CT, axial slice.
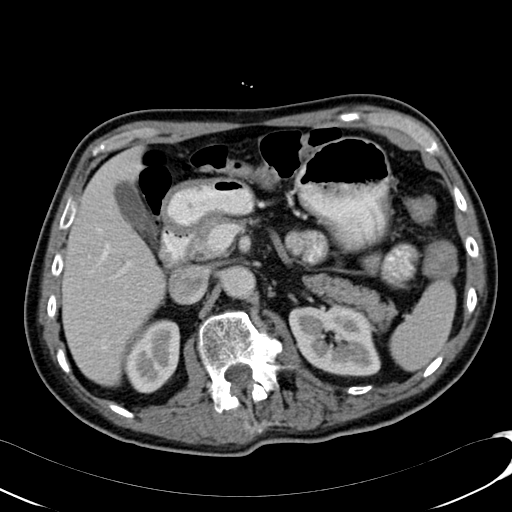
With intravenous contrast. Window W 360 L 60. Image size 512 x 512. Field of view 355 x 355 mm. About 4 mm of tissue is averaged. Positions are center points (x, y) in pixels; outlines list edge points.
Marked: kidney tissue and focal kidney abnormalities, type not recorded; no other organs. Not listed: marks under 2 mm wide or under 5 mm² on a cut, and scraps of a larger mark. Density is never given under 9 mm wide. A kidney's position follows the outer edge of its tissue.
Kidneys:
Right kidney tissue: outline (158, 323) (174, 323) (179, 330) (180, 348) (178, 363) (176, 369) (163, 383) (153, 390) (153, 392) (139, 393) (140, 391) (133, 385) (131, 377) (126, 369) (126, 359) (130, 347) (134, 341) (147, 331) (151, 326), at the level of its upper third. Left kidney tissue: outline (308, 308) (316, 309) (324, 314) (334, 308) (348, 309) (362, 314) (369, 324) (374, 349) (380, 360) (376, 372) (372, 374) (335, 373) (328, 371) (326, 369) (319, 368) (315, 364) (308, 361) (301, 351) (299, 343) (291, 328) (289, 321) (290, 315) (295, 311) (304, 310).
No abnormality is recorded in either kidney on this cut.